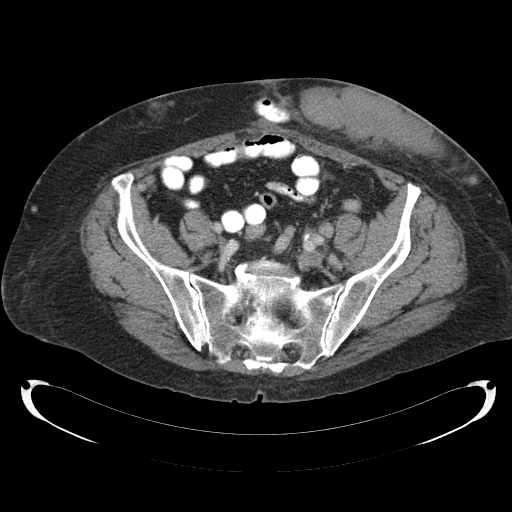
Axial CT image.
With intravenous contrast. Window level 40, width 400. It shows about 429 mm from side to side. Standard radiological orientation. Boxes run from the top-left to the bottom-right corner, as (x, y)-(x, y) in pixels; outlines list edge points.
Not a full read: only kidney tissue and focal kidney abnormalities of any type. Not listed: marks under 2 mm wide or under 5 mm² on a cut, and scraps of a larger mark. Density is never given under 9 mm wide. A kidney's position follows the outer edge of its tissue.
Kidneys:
The slice lies below the level of the kidney, by roughly 9 cm; no kidney tissue is cut.